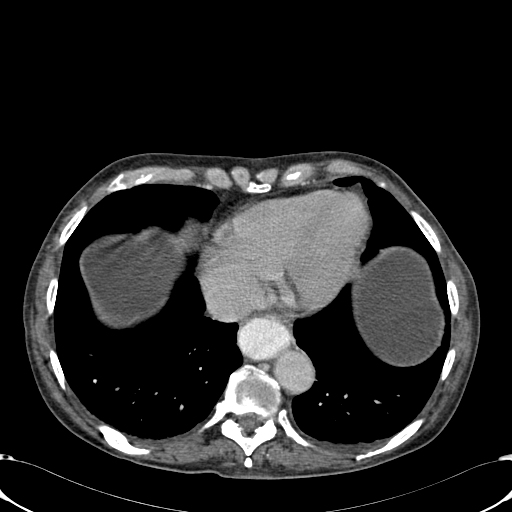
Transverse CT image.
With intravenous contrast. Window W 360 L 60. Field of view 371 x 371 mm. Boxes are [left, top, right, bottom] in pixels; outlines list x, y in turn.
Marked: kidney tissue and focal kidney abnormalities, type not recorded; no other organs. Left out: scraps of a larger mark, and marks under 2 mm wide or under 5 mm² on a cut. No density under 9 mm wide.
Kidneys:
The slice lies above the level of the kidneys, by about 11 cm; no kidney tissue is cut.